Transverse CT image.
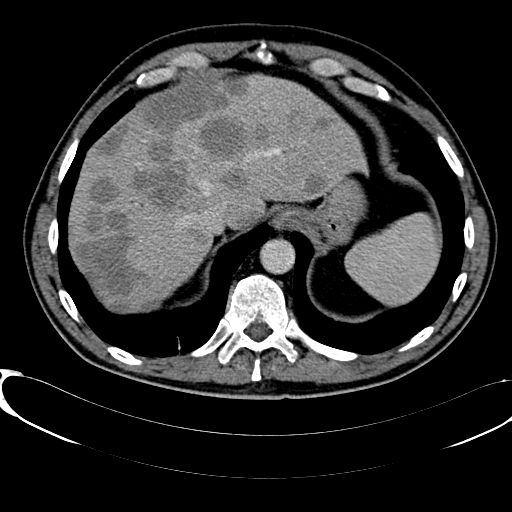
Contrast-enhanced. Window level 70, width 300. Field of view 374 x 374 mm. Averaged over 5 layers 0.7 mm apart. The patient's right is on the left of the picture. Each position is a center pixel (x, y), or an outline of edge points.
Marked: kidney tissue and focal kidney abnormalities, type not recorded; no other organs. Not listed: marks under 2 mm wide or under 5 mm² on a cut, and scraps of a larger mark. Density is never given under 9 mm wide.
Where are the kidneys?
No kidney is on this slice, which lies about 3 cm above the level of the kidneys.
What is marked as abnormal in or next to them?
None.